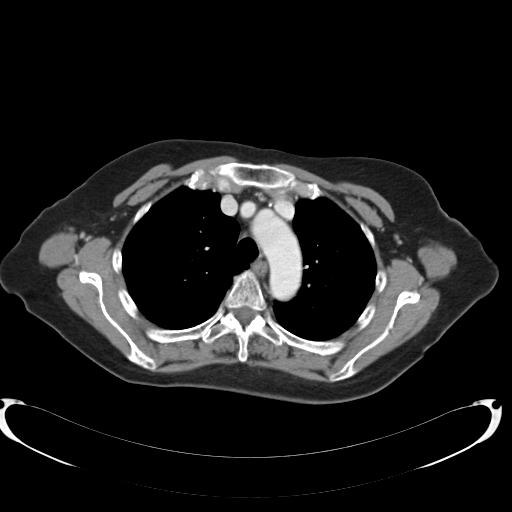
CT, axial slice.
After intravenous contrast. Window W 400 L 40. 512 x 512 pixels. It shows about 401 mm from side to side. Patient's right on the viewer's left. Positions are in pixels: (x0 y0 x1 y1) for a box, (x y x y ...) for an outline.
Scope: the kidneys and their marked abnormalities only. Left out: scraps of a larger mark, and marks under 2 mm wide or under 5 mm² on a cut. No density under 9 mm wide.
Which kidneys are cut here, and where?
This slice is about 18 cm above the level of the kidneys and shows no kidney.
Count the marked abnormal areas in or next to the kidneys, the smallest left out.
None.